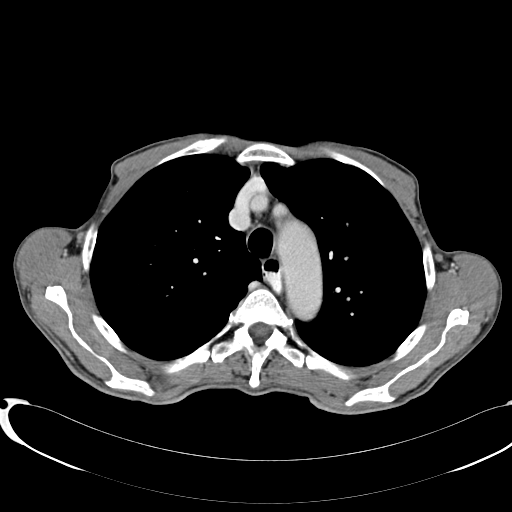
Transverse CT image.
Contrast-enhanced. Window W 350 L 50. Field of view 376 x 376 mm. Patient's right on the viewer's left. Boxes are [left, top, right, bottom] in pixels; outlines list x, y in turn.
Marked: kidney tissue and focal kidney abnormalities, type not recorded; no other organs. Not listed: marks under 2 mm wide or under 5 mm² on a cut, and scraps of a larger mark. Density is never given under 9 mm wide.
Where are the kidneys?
No kidney is on this slice, which lies about 19 cm above the level of the kidneys.
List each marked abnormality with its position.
None.